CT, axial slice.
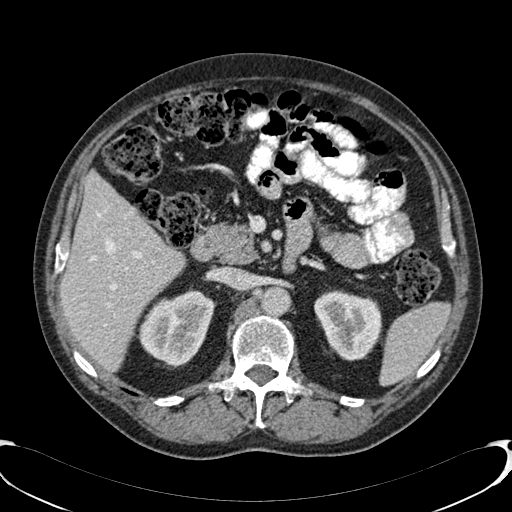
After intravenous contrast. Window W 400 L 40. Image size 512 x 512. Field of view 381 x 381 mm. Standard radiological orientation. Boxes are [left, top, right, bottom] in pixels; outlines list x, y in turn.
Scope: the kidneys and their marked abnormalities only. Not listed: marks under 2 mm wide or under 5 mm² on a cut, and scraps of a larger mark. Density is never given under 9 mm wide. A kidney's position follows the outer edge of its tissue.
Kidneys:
Right kidney [139, 290, 216, 368], at the level of its upper pole. Left kidney tissue: [312, 291, 382, 363], at the level of its upper pole.
No focal abnormality is recorded in either kidney on this cut.